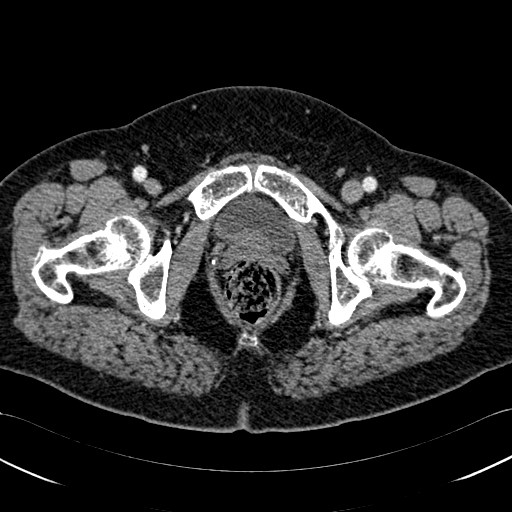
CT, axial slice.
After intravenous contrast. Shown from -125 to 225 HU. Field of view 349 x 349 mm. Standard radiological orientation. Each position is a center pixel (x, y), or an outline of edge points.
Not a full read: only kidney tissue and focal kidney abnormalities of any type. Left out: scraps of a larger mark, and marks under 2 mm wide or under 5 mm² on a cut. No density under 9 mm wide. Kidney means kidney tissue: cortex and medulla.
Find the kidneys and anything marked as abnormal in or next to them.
The slice lies below the level of the kidneys, by roughly 17 cm; no kidney tissue is cut.